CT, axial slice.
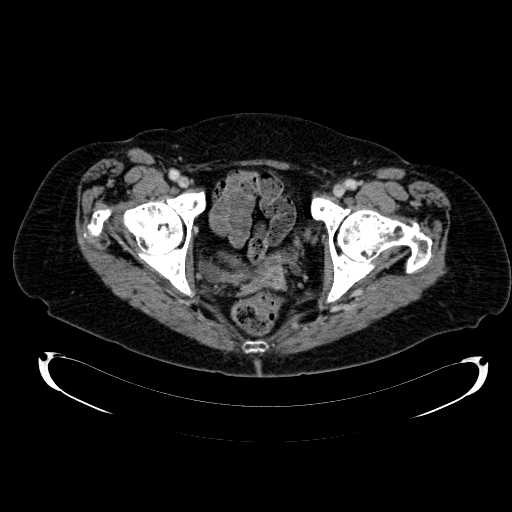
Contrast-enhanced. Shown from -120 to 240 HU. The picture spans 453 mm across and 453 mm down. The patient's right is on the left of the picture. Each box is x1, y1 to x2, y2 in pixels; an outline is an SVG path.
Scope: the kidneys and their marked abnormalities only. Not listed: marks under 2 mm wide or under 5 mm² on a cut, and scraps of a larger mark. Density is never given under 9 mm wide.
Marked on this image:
No kidney is on this slice, which lies about 15 cm below the level of the kidneys.